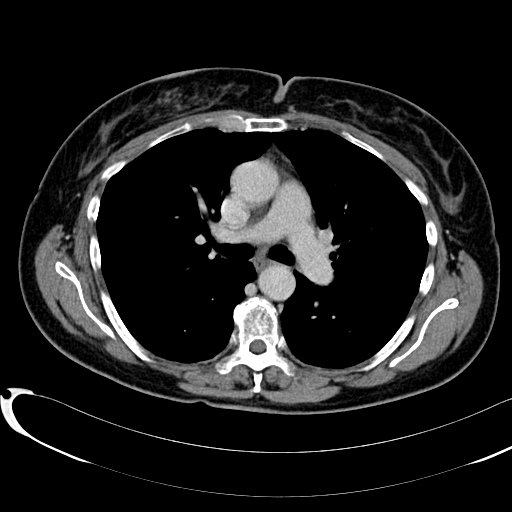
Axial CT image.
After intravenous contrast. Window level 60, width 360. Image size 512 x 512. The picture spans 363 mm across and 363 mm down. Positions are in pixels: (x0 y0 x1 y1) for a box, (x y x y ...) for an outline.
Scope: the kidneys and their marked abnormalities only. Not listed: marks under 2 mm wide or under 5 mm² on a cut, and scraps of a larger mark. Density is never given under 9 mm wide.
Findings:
No kidney is on this slice, which lies roughly 15 cm above the level of the kidneys.